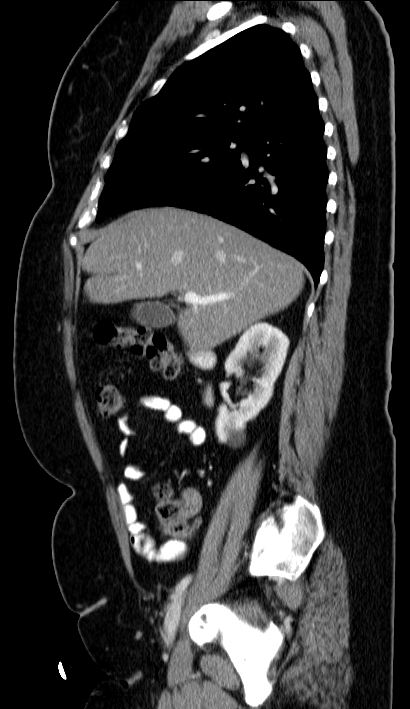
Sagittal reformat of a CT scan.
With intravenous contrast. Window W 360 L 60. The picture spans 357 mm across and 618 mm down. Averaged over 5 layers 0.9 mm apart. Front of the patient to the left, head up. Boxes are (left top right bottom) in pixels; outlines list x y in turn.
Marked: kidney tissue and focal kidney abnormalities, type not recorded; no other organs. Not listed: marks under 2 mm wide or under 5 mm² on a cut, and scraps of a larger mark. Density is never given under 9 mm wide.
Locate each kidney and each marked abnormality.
Right kidney tissue: outline (261 322 265 322 279 329 287 337 289 346 287 350 285 363 274 384 272 396 266 406 243 429 232 427 229 428 226 431 226 442 221 442 217 434 216 426 219 408 221 405 226 405 230 411 238 409 240 407 241 401 254 390 256 381 262 373 264 348 262 346 259 346 247 356 242 366 238 367 233 372 226 371 226 360 243 334 252 326).
| Finding | Site and notes | Size | Density | Location |
|---|---|---|---|---|
| lesion, right kidney | lower pole | 20 mm | average density 20 HU, lower than the kidney tissue beside it (about 155 HU) | outline (230 427 242 429 246 433 247 440 246 443 243 446 238 448 233 448 228 446 226 440 226 430) |